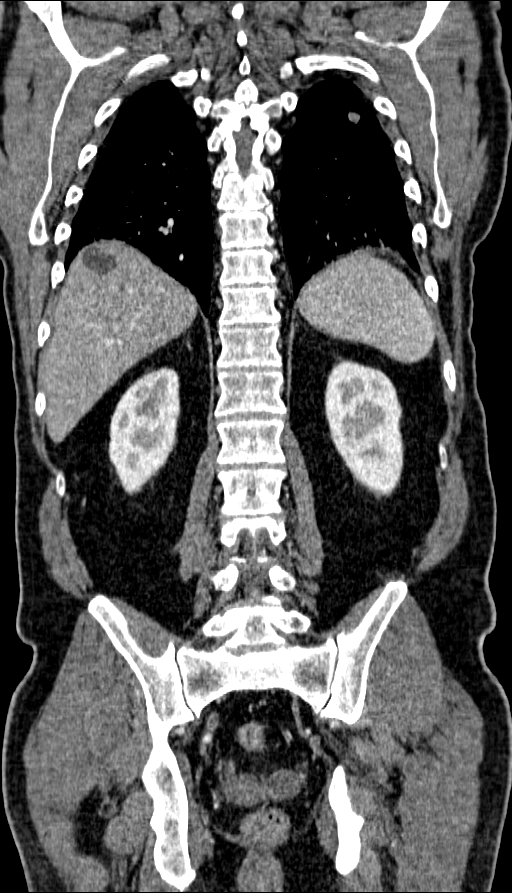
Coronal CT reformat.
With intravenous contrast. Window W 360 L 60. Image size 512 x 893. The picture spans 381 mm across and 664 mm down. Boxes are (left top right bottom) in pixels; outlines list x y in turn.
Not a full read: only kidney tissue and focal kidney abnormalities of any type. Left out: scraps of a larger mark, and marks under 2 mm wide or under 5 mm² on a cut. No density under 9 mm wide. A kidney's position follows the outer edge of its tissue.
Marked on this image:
Right kidney tissue: outline (161 367 169 367 173 369 179 379 179 417 177 419 175 445 172 451 169 453 165 463 157 471 156 474 137 492 127 492 110 459 109 444 111 440 111 420 116 412 118 404 124 395 128 392 130 387 141 377 153 371 157 371). Left kidney tissue: outline (340 361 353 361 363 367 368 367 370 369 378 369 391 381 394 386 396 396 398 398 400 408 402 410 402 419 400 421 400 436 403 441 403 468 402 473 400 475 399 484 395 490 387 496 380 496 372 492 363 484 361 484 349 471 347 465 340 456 333 443 327 415 325 413 325 394 327 392 328 377).
The left kidney has an abnormality of 6 by 4 mm, upper pole, at (363 400 373 406).